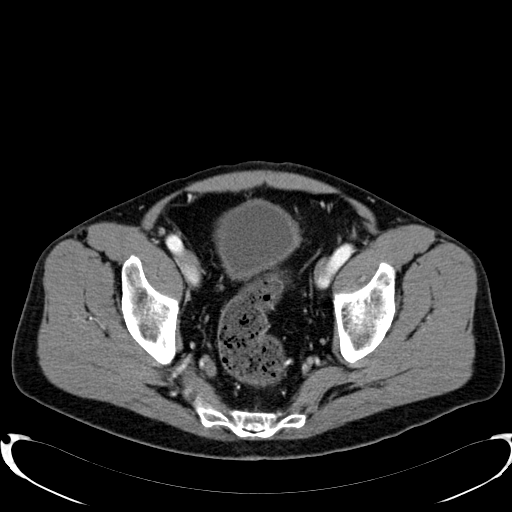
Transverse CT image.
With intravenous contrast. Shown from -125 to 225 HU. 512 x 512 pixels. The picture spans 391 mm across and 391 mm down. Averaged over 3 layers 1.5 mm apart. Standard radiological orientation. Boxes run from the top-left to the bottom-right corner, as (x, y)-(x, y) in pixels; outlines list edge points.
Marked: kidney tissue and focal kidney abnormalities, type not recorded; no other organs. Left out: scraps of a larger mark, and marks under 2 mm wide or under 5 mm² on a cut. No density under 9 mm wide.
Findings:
The slice lies below the level of the kidney, by about 12 cm; no kidney tissue is cut.